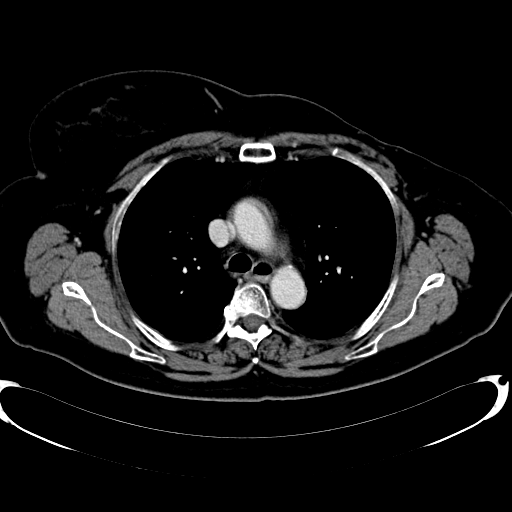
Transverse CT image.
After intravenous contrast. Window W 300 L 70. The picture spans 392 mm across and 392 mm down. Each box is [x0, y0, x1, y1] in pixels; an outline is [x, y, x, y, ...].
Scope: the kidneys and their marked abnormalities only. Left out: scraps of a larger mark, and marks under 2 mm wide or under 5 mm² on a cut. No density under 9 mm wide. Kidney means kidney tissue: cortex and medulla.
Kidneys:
This slice is roughly 16 cm above the level of the kidneys and shows no kidney.